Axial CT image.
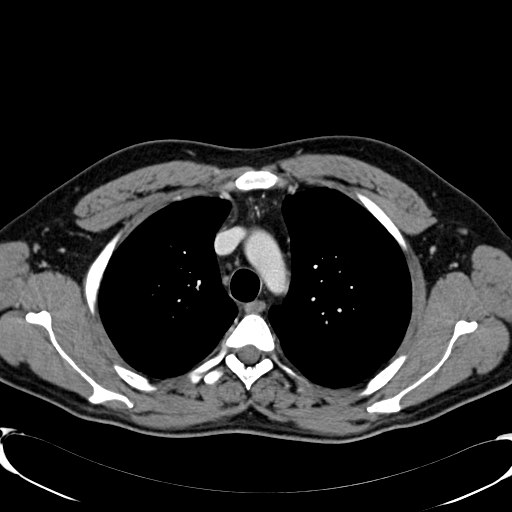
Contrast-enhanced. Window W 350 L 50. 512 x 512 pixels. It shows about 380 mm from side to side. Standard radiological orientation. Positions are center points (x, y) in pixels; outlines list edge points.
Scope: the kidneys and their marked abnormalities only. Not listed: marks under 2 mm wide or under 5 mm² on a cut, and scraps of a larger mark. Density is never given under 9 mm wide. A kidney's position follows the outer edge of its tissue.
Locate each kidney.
No kidney is on this slice, which lies roughly 18 cm above the level of the kidneys.
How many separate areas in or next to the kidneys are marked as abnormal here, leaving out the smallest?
None.